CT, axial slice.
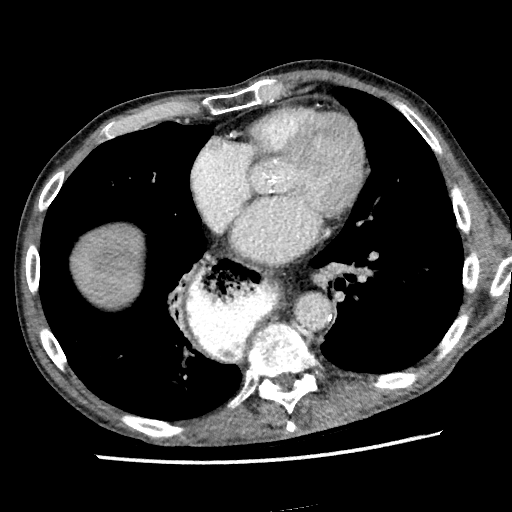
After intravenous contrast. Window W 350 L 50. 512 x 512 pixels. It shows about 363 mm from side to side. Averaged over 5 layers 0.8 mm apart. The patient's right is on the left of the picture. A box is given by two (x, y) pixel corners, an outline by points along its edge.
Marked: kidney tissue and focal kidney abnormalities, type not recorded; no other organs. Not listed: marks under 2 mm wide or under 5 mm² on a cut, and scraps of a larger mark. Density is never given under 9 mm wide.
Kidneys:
This slice is about 5 cm above the level of the kidneys and shows no kidney.